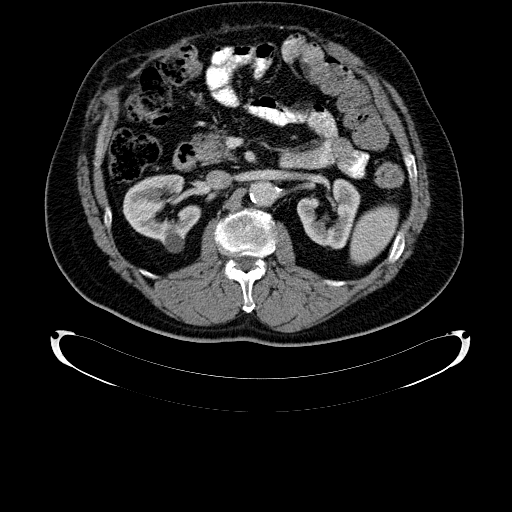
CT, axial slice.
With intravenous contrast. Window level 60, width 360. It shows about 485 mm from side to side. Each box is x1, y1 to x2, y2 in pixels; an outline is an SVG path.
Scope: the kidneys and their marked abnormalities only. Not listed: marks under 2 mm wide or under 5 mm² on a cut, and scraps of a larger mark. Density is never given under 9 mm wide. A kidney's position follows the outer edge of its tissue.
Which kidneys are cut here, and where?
Right kidney tissue: outline M162 175L181 176L184 180V184L180 192L165 193L156 200L157 207H155L152 211L154 213V217L158 221L176 223L178 220L179 213L187 207L197 206L201 209V215L199 219L187 233L185 239L179 236L172 228L165 231V244L157 239L150 238L137 231L127 220L123 207L124 199L128 191L132 187L150 177Z, at the level of its interpolar region. The left renal parenchyma is at x1=295 y1=177 x2=362 y2=250.
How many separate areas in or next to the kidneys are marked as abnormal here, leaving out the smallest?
One.
- The right kidney has a focal lesion of 26 mm, posterior part, at x1=164 y1=227 x2=186 y2=255; mean about 15 HU, darker than the nearby kidney tissue (about 105 HU).
The left kidney shows no marked focal lesion here.